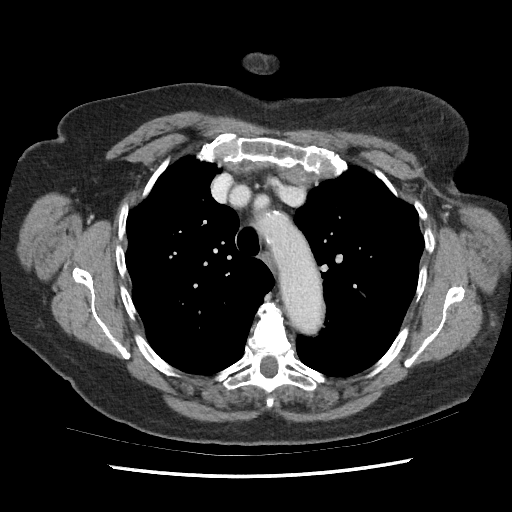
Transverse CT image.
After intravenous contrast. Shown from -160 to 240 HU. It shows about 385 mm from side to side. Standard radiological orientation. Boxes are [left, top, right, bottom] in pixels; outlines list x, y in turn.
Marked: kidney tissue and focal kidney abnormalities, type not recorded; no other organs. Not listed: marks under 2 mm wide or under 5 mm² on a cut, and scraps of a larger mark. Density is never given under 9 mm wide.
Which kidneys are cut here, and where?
This slice is roughly 14 cm above the level of the kidneys and shows no kidney.
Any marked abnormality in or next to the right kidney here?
No.
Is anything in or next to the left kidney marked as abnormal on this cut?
No.